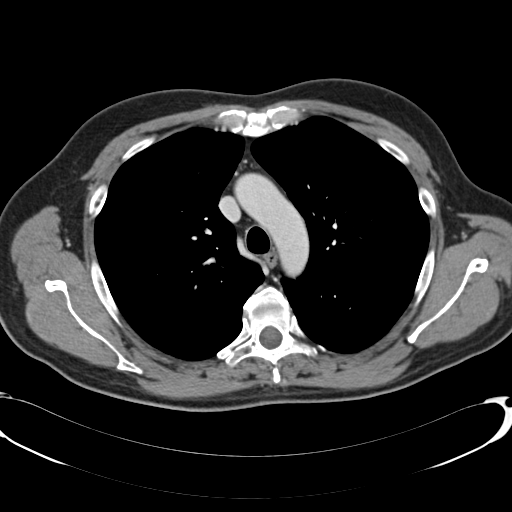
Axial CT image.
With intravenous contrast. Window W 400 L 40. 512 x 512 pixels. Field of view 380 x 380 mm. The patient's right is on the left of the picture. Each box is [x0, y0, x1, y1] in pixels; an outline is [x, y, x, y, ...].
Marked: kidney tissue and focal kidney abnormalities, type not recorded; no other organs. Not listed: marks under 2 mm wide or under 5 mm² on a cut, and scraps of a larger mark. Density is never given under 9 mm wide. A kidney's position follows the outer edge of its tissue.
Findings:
No kidney is on this slice, which lies roughly 17 cm above the level of the kidneys.